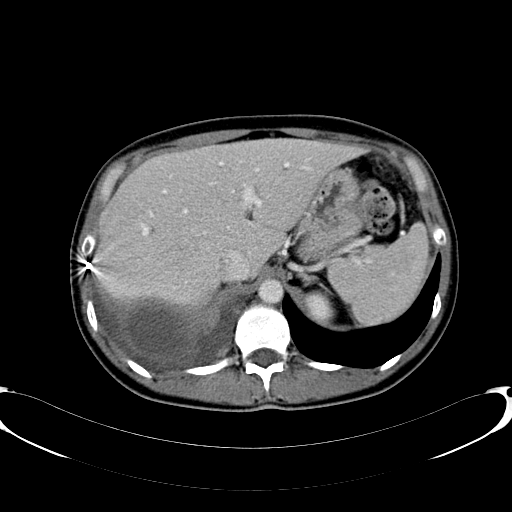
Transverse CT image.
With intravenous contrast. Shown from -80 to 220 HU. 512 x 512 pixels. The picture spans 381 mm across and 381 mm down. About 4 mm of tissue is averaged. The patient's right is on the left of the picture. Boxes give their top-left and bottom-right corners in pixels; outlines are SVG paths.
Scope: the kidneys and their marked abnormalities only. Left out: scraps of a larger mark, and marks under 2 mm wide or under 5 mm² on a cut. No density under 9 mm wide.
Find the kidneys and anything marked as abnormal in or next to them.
No right kidney on this image. The left renal parenchyma is at x1=306 y1=290 x2=334 y2=322.
No focal abnormality is marked in the left kidney on this image.